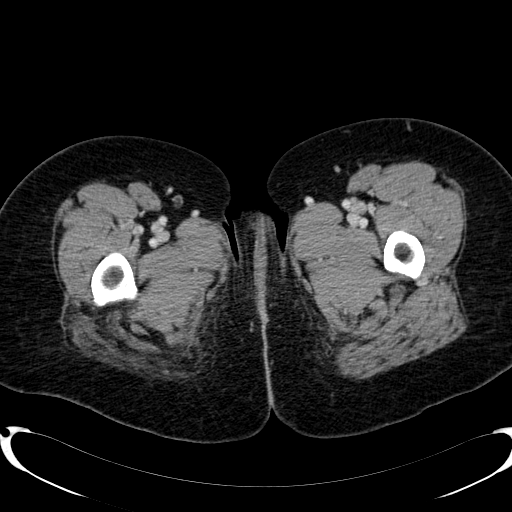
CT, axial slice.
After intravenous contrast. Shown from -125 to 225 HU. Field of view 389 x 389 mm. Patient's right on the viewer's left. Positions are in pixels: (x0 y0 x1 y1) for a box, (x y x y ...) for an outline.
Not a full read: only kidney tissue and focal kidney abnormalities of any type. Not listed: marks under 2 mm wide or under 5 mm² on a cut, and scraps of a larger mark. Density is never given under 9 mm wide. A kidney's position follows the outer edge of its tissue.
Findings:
The slice lies below the level of the kidneys, by about 25 cm; no kidney tissue is cut.